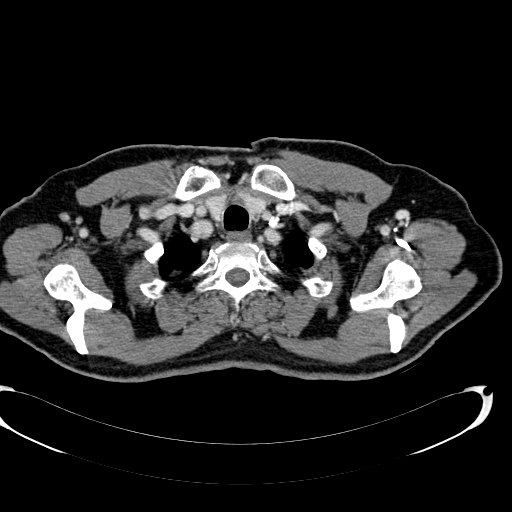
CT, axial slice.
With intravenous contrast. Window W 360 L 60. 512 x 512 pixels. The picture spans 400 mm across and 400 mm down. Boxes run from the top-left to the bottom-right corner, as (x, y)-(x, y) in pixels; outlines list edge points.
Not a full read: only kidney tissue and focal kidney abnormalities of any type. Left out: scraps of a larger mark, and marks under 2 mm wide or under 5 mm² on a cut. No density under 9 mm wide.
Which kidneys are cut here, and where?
This slice is about 28 cm above the level of the kidney and shows no kidney.
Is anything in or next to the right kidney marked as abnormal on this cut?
No.
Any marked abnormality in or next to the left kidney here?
No.